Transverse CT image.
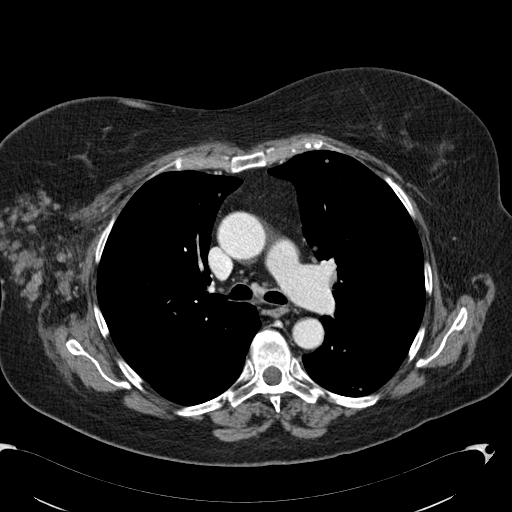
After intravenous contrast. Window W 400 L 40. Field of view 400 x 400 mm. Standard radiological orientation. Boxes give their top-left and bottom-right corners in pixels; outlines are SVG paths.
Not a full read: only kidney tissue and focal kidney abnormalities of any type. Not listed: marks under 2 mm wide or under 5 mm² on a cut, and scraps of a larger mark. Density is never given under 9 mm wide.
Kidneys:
This slice is about 14 cm above the level of the kidneys and shows no kidney.